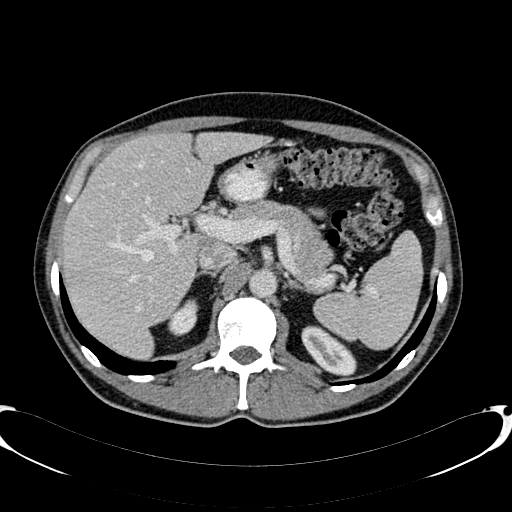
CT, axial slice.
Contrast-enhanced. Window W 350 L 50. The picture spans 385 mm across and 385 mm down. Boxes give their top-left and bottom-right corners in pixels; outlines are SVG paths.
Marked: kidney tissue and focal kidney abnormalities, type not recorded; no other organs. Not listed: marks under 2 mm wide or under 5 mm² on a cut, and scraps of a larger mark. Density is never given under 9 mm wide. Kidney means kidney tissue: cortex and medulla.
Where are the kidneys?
Right kidney x1=168 y1=297 x2=199 y2=336; the slice crosses its upper third. The left renal parenchyma is at x1=300 y1=326 x2=358 y2=378, at the level of its upper third.
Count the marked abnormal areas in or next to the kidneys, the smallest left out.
None.
No focal abnormality is recorded in either kidney on this cut.